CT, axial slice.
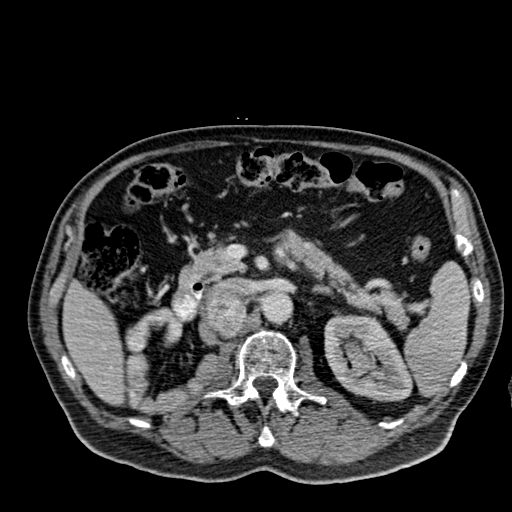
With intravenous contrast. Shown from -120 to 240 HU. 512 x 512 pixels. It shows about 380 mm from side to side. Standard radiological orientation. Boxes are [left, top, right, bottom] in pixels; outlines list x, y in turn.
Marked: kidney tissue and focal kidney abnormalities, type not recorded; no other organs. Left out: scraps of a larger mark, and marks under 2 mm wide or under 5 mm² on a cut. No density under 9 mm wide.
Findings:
The right renal parenchyma is at [202, 290, 249, 339], as outlined; it is close to the midline and possibly not kidney. Left kidney [323, 314, 415, 404]; the slice crosses its upper pole.
No focal lesion is recorded in either kidney on this cut.